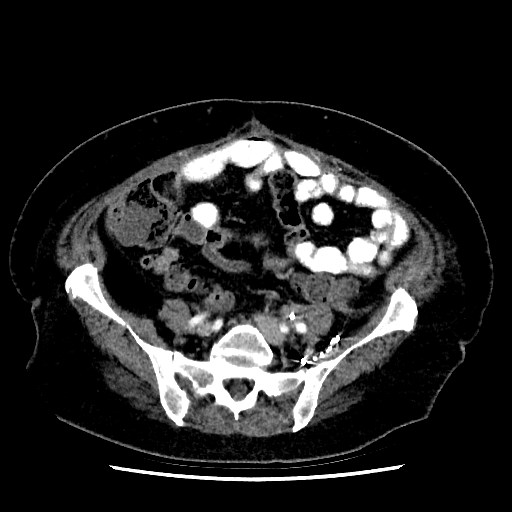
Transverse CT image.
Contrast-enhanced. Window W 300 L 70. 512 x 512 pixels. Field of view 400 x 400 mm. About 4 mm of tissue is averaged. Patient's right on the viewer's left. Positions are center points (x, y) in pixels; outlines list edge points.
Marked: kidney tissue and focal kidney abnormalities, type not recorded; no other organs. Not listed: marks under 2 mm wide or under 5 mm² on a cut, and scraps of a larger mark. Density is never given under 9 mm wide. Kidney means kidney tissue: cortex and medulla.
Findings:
No kidney is on this slice, which lies roughly 5 cm below the level of the kidneys.